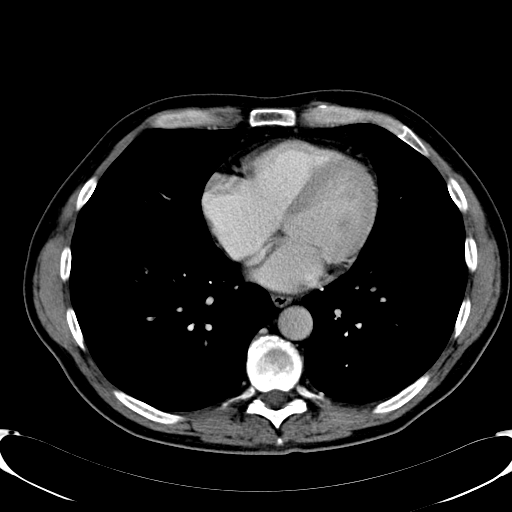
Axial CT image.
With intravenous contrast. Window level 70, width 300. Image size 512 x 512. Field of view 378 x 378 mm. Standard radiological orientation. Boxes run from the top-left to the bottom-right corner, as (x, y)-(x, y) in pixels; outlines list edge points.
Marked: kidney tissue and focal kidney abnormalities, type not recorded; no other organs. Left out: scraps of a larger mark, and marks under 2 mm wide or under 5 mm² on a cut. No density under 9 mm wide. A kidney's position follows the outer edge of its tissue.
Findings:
The slice lies above the level of the kidney, by about 10 cm; no kidney tissue is cut.